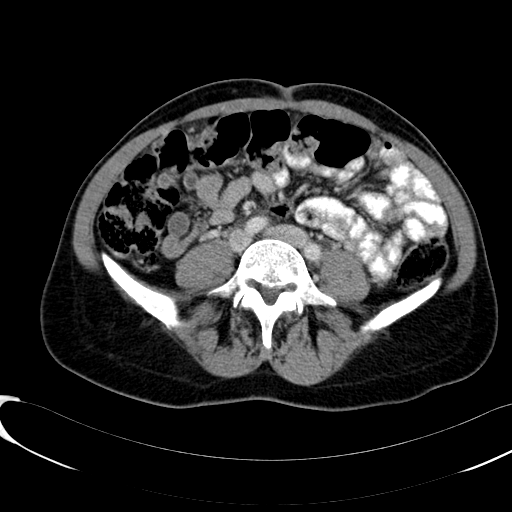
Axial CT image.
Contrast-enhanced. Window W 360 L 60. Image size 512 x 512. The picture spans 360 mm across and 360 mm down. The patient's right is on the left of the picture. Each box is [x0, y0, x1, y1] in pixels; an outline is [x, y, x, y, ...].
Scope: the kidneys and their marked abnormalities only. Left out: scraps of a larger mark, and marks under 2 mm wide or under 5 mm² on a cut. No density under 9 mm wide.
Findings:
No kidney is on this slice, which lies roughly 3 cm below the level of the kidneys.